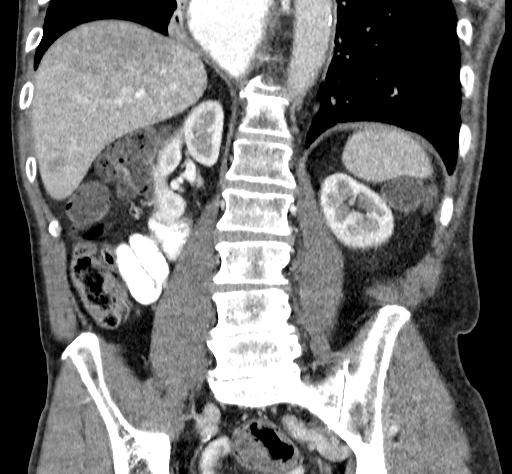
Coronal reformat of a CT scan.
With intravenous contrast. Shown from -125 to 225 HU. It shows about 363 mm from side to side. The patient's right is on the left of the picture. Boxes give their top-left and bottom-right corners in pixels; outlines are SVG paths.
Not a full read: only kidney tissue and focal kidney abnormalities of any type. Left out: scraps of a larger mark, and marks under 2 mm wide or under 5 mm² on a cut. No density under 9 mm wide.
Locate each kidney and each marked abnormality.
Right kidney tissue: x1=153 y1=99 x2=226 y2=222. Left kidney tissue: x1=318 y1=171 x2=396 y2=251.
No focal abnormality is marked in either kidney on this image.